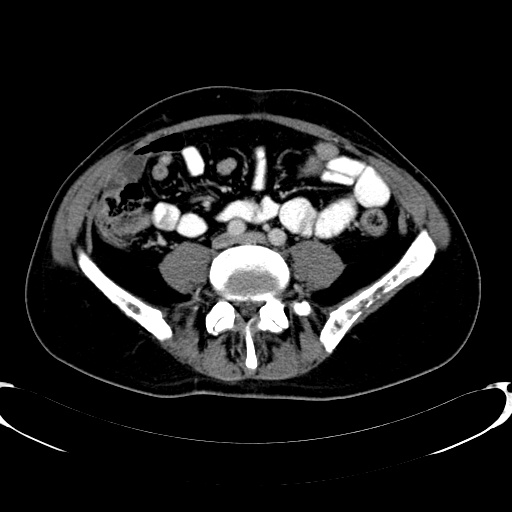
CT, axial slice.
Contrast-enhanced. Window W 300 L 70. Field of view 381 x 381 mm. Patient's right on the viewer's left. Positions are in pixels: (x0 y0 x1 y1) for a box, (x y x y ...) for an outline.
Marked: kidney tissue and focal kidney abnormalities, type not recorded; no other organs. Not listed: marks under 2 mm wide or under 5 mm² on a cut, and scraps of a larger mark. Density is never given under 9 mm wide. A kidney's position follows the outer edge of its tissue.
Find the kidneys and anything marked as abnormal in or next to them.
This slice is roughly 5 cm below the level of the kidneys and shows no kidney.